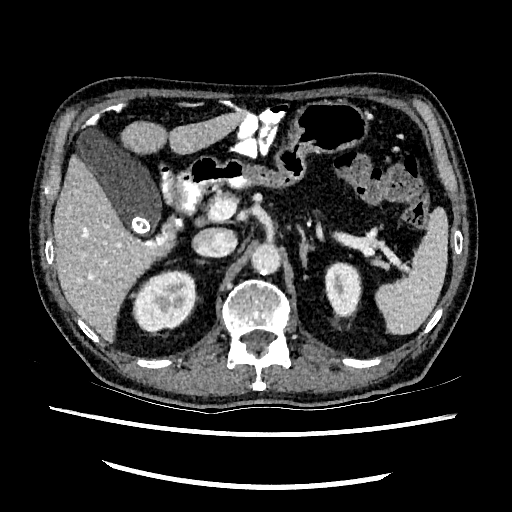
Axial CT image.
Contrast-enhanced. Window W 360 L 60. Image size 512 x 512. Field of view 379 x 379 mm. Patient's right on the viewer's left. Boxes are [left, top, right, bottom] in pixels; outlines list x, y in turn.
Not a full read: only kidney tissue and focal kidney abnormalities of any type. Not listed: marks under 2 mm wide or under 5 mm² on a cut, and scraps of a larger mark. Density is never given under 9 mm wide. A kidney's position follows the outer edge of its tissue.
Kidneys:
Right kidney [133, 271, 198, 333]; the slice crosses its upper pole. The left renal parenchyma is at [324, 261, 364, 318], cut through its upper pole.
No focal abnormality is marked in either kidney on this image.